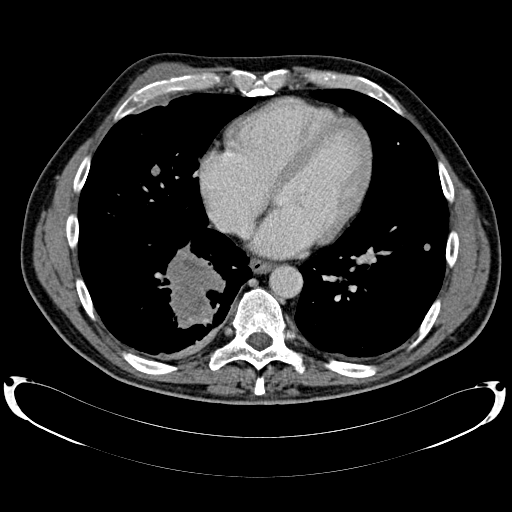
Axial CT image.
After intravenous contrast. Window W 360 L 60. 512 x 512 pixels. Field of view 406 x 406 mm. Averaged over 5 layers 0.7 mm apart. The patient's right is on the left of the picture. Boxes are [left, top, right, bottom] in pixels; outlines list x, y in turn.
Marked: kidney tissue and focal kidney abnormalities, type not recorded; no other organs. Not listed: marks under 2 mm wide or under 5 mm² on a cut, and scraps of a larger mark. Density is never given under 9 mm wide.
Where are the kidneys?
No kidney is on this slice, which lies about 9 cm above the level of the kidneys.
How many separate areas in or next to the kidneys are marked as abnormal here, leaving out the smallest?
None.